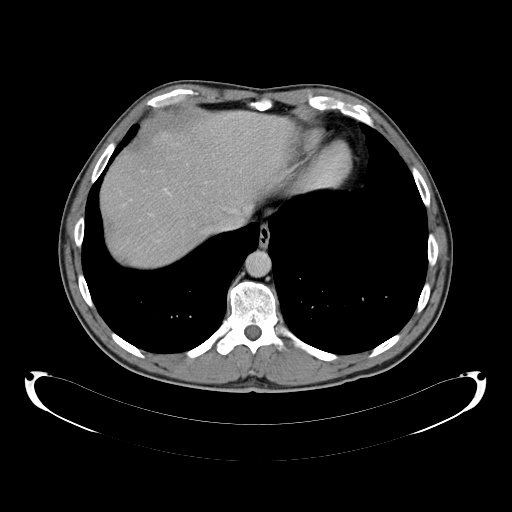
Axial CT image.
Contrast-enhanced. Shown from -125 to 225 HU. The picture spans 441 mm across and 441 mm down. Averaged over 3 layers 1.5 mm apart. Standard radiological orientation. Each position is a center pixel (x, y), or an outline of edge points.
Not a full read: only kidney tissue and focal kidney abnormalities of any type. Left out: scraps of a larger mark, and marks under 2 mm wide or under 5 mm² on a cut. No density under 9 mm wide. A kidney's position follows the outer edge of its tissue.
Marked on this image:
No kidney is on this slice, which lies roughly 5 cm above the level of the kidneys.